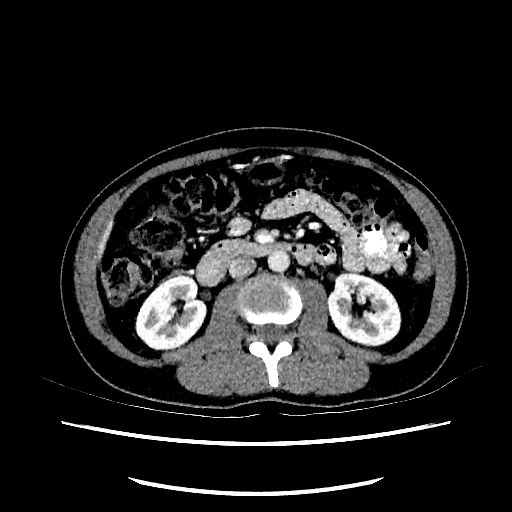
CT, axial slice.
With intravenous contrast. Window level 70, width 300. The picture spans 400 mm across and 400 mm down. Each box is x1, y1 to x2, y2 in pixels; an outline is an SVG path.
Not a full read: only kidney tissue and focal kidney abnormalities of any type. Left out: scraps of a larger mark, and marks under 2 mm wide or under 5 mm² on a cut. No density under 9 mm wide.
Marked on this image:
The right renal parenchyma is at x1=134 y1=274 x2=208 y2=351. Left kidney x1=326 y1=271 x2=402 y2=347.
No focal abnormality is marked in either kidney on this image.